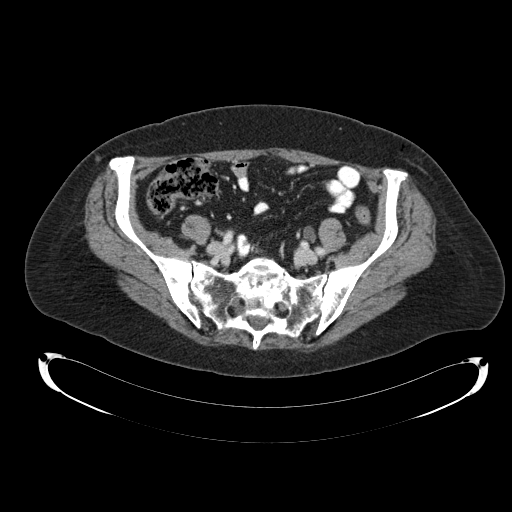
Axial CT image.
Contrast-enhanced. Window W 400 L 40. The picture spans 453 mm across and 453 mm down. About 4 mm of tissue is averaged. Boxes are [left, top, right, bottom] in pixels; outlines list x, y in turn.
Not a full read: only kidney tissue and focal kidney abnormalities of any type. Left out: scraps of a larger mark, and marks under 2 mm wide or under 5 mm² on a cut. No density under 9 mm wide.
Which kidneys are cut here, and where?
This slice is roughly 6 cm below the level of the kidneys and shows no kidney.
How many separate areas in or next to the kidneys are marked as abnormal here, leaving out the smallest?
None.